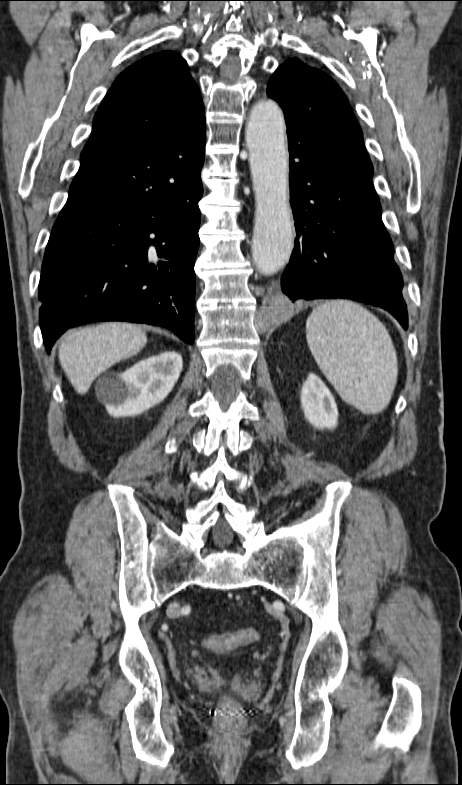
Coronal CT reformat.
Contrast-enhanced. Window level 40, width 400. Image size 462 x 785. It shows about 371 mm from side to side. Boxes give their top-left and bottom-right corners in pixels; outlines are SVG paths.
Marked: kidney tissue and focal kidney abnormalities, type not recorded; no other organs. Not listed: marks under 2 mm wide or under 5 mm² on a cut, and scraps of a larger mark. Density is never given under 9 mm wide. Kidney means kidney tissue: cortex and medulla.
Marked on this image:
Right kidney tissue: outline M167 351H177L181 355L182 367L173 389L169 392L164 400L147 411L139 415H135L133 417H123L119 419L110 415L105 406L118 405L122 403L129 394L128 389L121 379L120 374L124 373L125 370L133 366L137 362L147 359L152 355H158L160 353H165Z. Left kidney tissue: x1=298 y1=371 x2=340 y2=432.
Focal abnormality of the right kidney, lateral part, 2.8 x 2.7 cm, at x1=95 y1=371 x2=130 y2=406; average density 10 HU, lower than the kidney tissue beside it (about 130 HU).
No focal abnormality is marked in the left kidney on this image.